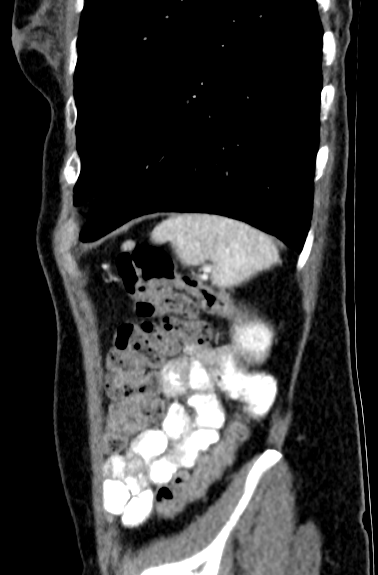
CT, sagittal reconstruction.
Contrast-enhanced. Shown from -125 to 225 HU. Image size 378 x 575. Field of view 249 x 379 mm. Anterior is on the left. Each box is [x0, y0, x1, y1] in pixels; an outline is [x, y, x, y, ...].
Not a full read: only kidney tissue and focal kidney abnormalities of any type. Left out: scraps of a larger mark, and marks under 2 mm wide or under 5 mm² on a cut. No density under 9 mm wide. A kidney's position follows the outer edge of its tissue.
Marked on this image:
Left kidney tissue: [230, 309, 276, 366].
No lesion is recorded in the left kidney on this cut.